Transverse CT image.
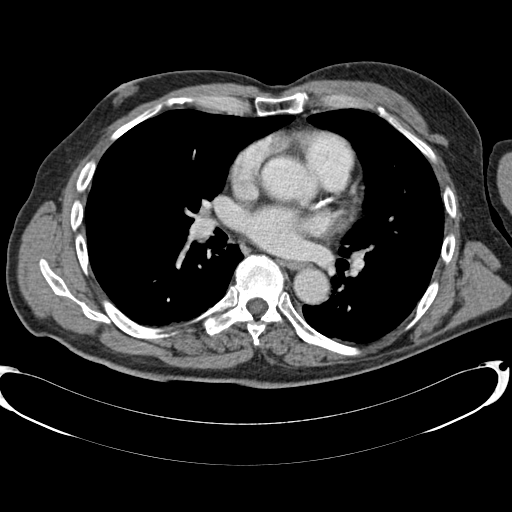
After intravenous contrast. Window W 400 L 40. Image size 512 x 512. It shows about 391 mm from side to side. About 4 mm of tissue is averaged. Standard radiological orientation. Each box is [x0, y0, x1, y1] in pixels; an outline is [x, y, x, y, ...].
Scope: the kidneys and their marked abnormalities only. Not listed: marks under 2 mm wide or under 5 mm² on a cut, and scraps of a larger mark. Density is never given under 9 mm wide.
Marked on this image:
No kidney is on this slice, which lies roughly 14 cm above the level of the kidneys.